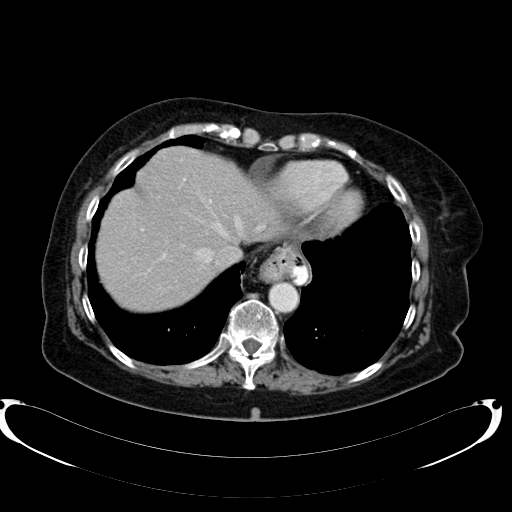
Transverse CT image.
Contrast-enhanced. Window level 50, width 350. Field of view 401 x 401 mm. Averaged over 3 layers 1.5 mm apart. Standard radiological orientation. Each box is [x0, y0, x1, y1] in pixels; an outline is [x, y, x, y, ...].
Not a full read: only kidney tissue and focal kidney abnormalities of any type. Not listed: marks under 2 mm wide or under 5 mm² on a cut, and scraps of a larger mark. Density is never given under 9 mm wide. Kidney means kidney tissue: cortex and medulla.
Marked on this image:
No kidney is on this slice, which lies roughly 4 cm above the level of the kidneys.